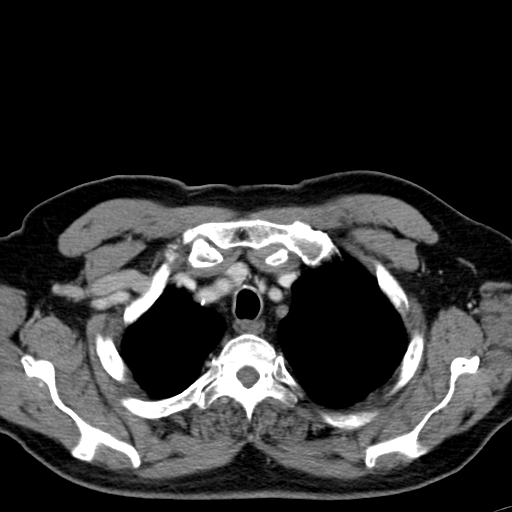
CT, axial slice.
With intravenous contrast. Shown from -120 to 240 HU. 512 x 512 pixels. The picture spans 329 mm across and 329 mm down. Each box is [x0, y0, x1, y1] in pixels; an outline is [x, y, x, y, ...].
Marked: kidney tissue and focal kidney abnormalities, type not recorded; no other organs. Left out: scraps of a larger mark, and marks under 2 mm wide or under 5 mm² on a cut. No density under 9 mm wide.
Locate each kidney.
No kidney is on this slice, which lies about 20 cm above the level of the kidneys.
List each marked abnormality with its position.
None.